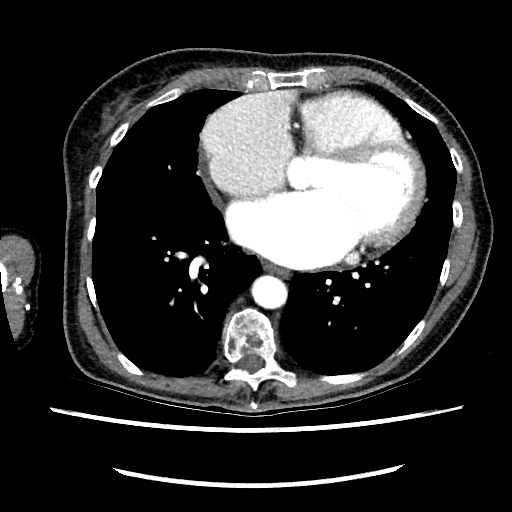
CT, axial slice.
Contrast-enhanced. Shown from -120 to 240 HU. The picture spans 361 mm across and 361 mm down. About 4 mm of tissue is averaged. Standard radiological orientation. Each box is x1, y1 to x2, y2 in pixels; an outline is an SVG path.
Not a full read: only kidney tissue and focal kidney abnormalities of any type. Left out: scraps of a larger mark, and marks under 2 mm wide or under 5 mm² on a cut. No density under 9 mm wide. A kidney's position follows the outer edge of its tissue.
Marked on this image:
No kidney is on this slice, which lies roughly 5 cm above the level of the kidneys.